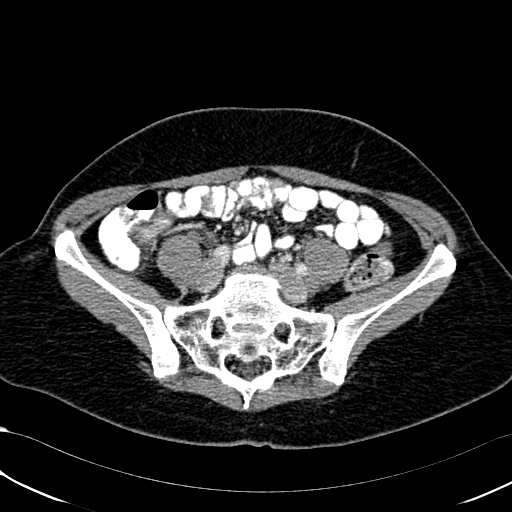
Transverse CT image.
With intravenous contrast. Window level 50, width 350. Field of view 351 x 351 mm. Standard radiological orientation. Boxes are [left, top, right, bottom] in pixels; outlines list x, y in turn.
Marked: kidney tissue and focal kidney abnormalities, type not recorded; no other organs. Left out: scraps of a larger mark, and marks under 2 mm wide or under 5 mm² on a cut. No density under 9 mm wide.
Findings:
No kidney is on this slice, which lies roughly 6 cm below the level of the kidneys.